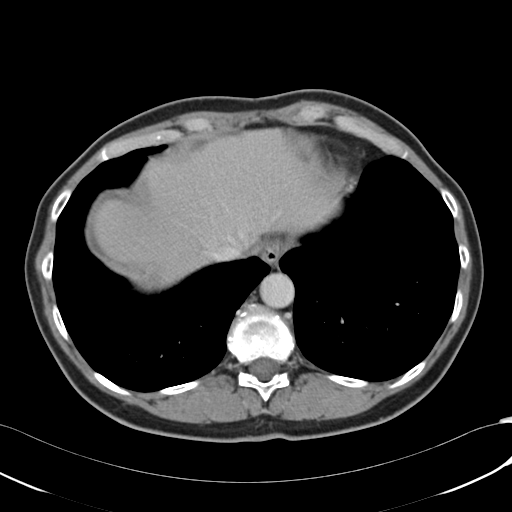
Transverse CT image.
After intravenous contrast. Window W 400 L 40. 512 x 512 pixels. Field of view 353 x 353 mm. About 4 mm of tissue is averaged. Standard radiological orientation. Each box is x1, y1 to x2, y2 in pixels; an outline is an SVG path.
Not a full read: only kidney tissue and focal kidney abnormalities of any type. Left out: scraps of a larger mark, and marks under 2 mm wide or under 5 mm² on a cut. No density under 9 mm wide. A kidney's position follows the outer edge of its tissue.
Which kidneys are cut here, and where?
The slice lies above the level of the kidneys, by about 3 cm; no kidney tissue is cut.
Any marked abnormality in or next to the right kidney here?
No.
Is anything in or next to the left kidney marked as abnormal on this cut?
No.